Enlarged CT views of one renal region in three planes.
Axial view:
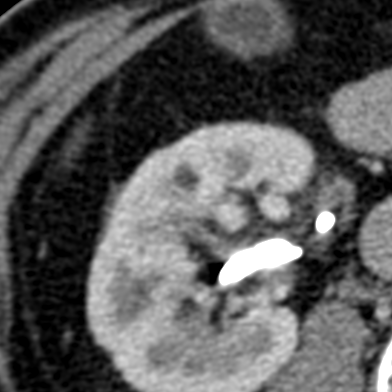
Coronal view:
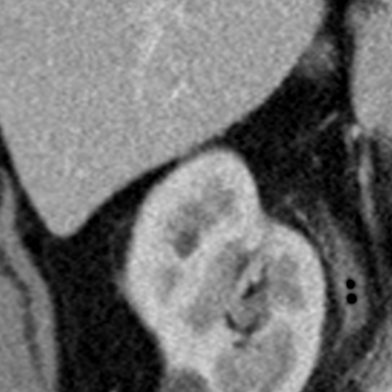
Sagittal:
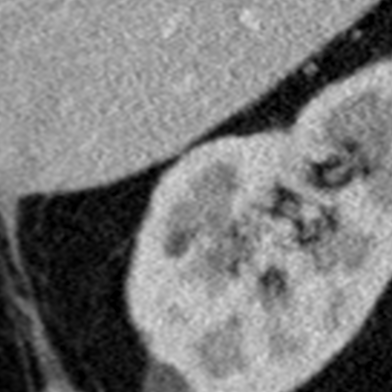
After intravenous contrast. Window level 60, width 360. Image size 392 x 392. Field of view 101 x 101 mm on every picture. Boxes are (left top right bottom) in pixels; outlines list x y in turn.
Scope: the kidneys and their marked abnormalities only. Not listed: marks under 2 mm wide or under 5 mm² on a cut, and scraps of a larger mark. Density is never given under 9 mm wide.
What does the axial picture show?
Right kidney tissue: outline (225 123 269 124 276 129 295 133 309 147 314 157 314 167 310 178 303 185 296 188 279 189 269 182 257 183 252 189 228 196 219 207 214 208 200 221 198 230 186 239 186 255 189 258 189 288 184 301 184 310 190 319 206 319 212 325 219 325 230 314 242 314 256 299 272 300 276 307 287 309 295 315 296 345 291 349 283 366 275 372 274 377 268 378 260 388 253 391 141 391 134 389 113 365 109 351 98 343 97 336 86 315 85 295 89 274 97 255 97 246 100 243 100 237 105 234 109 211 117 198 118 191 132 177 134 171 142 166 145 159 156 153 161 153 164 148 183 141 192 133), at the level of its mid portion.
- Abnormality of the right kidney, anterior part, 7 x 6 mm, at (172 163 201 192).
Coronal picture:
Right kidney tissue: outline (219 148 229 149 238 156 252 176 256 197 265 221 273 229 294 233 311 244 319 261 325 282 322 333 318 355 309 380 300 391 209 391 205 382 196 372 191 370 167 371 166 359 161 347 145 325 139 312 132 306 124 287 124 270 132 232 145 200 158 183 185 161 200 152) (partly outside the picture).
- Right renal abnormality, at (155 367 211 391); cut off by the picture's edge.
- 8 x 7 mm abnormality of the right kidney, lateral part, at (171 229 202 261).
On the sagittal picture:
Right kidney tissue: outline (382 59 391 59 391 278 386 289 381 293 355 335 330 361 297 389 291 391 194 391 192 386 172 365 155 360 135 323 131 310 129 286 134 258 158 183 191 149 218 137 250 136 262 130 286 127 298 118 302 109 316 94 348 74) (cut off by the picture's edge).
Abnormality of the right kidney, at (138 360 197 391); partly outside the picture.
Abnormality of the right kidney, anterior part, 8 x 6 mm, at (160 229 193 261).
The abnormality at (172 163 201 192) (axial), (171 229 202 261) (coronal) and (160 229 193 261) (sagittal) is one and the same: right kidney, anterior part, at the junction of the lower pole and mid portion, transverse 7 mm, AP 7 mm, craniocaudal 7 mm.